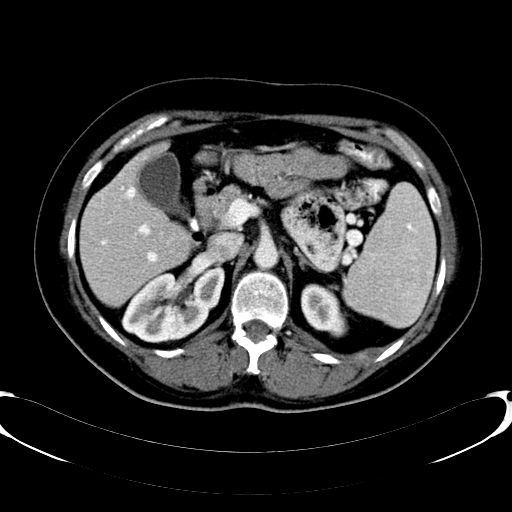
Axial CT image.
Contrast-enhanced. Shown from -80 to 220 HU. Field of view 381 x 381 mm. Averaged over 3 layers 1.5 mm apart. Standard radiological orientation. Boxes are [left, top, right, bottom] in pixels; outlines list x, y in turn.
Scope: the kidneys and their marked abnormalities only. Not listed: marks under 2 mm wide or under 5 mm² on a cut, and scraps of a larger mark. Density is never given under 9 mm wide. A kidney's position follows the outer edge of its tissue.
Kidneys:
Right kidney tissue: outline [216, 268, 222, 269, 223, 273, 225, 274, 225, 282, 221, 292, 219, 303, 215, 308, 209, 310, 209, 314, 205, 322, 195, 332, 180, 339, 152, 343, 137, 337, 135, 334, 130, 333, 125, 329, 123, 325, 123, 319, 131, 301, 137, 293, 154, 278, 161, 276, 163, 274, 172, 274, 175, 278, 176, 287, 172, 293, 172, 297, 161, 297, 154, 307, 157, 308, 163, 305, 175, 305, 176, 307, 182, 308, 190, 304, 195, 299, 195, 285, 202, 275, 209, 270], at the level of its interpolar region. Left kidney tissue: outline [308, 286, 322, 286, 335, 296, 339, 304, 341, 314, 344, 318, 344, 334, 340, 336, 333, 336, 328, 330, 315, 329, 307, 321, 304, 313, 302, 312, 301, 295, 302, 291], cut through its upper pole.
No focal lesion is recorded in either kidney on this cut.